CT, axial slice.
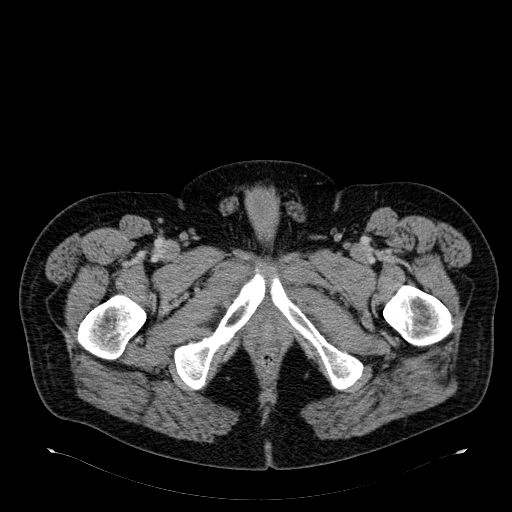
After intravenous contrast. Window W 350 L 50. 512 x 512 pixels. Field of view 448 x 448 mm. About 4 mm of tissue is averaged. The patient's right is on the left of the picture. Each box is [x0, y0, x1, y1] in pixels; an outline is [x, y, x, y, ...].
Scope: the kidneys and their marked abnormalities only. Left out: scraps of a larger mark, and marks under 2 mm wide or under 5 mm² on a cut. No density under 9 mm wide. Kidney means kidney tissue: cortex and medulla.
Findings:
No kidney is on this slice, which lies roughly 26 cm below the level of the kidneys.